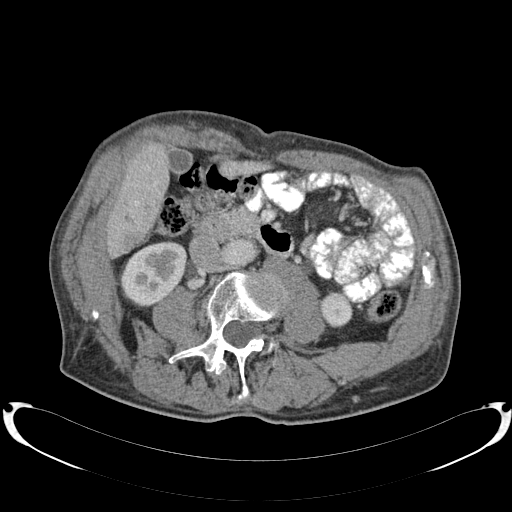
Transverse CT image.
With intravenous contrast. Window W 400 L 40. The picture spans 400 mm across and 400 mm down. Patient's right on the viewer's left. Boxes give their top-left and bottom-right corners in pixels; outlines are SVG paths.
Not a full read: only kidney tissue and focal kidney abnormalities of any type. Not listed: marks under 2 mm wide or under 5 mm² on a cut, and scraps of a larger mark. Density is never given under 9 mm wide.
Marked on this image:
Right kidney tissue: x1=118 y1=240 x2=188 y2=308; the slice crosses its lower pole. The left renal parenchyma is at x1=321 y1=290 x2=354 y2=328; the slice crosses its lower pole.
No lesion is recorded in either kidney on this cut.